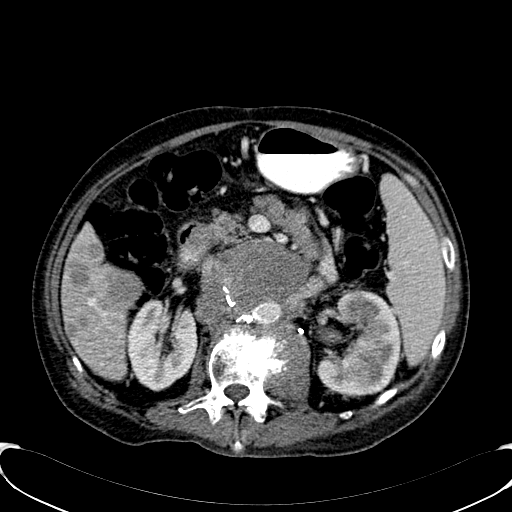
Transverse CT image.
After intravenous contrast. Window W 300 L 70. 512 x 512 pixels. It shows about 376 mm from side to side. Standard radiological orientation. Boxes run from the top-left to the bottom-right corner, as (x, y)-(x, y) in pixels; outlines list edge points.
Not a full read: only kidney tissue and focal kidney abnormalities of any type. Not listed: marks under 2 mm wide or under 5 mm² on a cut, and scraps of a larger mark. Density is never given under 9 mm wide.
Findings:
Right kidney (127, 299)-(199, 392); the slice crosses its mid portion. The left renal parenchyma is at (316, 290)-(402, 397), at the level of its mid portion.
No focal abnormality is recorded in either kidney on this cut.